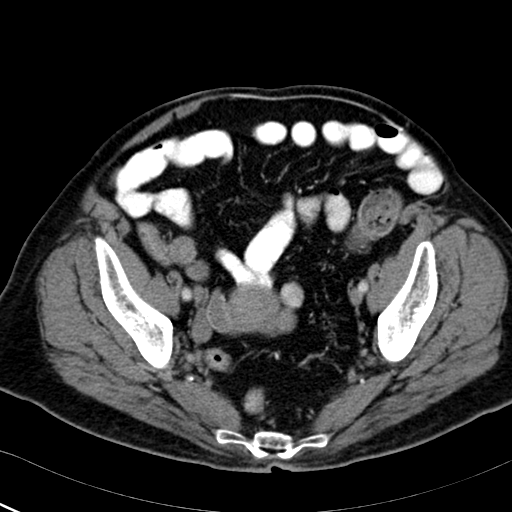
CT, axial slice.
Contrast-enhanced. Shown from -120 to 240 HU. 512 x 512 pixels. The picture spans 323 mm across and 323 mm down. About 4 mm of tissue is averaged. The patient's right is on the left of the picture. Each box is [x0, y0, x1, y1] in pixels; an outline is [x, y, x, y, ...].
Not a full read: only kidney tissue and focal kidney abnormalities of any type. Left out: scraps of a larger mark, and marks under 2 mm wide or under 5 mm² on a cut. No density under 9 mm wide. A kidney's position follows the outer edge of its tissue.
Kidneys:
The slice lies below the level of the kidneys, by about 11 cm; no kidney tissue is cut.